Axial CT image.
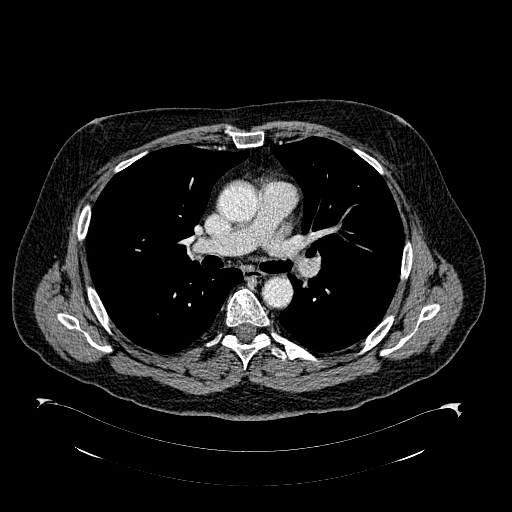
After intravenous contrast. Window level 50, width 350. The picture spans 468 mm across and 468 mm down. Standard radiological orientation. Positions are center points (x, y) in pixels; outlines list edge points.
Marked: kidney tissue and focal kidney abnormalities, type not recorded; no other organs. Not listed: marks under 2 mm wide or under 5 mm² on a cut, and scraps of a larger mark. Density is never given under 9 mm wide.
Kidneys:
The slice lies above the level of the kidneys, by roughly 15 cm; no kidney tissue is cut.